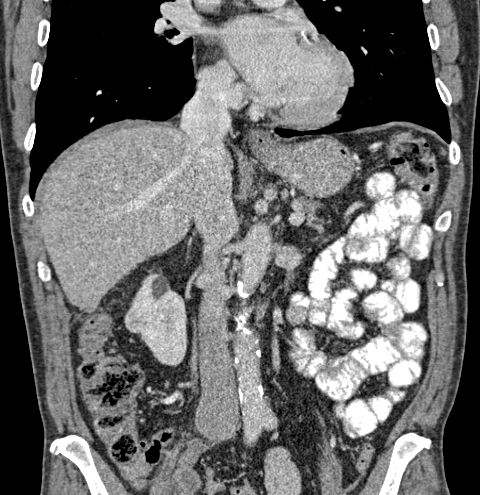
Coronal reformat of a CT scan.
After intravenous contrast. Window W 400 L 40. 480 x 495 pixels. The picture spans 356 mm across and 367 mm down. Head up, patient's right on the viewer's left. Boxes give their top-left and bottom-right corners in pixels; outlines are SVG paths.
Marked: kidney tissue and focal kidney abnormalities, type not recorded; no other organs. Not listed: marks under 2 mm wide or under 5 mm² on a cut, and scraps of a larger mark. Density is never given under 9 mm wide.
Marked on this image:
Right kidney tissue: outline M155 272H162L165 277H158L152 281L153 296L156 299H159L168 290H173L184 301L187 318V349L185 357L179 364L175 366L166 365L160 361L153 354L144 341L139 336L135 335L129 330L128 325L125 321L126 314L131 309L134 300L137 296L136 293L141 285L142 280L145 278H149Z. No left kidney on this image.
- The right kidney has a lesion of 10 x 8 mm, lateral part, at x1=127 y1=318 x2=143 y2=330.
- The right kidney has a lesion of 17 x 15 mm, outline M157 277H165L170 283V290L162 296L160 299H155L152 294V280Z; average density 10 HU, near water density, darker than the nearby kidney tissue (about 140 HU).